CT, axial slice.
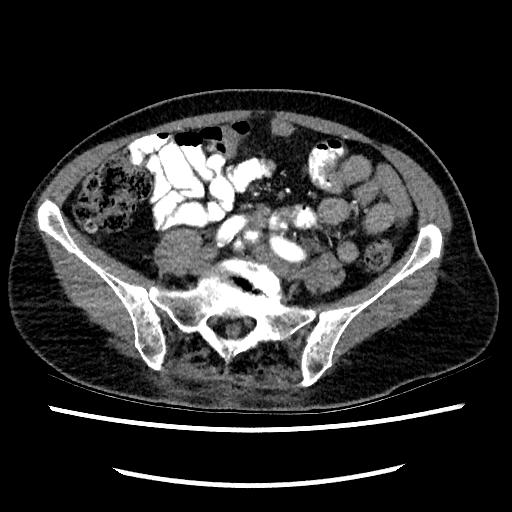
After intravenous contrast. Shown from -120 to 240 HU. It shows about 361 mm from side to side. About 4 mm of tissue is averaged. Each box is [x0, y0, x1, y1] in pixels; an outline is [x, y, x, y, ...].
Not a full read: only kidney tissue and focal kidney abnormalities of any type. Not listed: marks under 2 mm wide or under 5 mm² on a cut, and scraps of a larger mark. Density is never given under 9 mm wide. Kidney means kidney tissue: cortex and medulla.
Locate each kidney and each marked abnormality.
This slice is less than 3 cm below the level of the kidneys and shows no kidney.